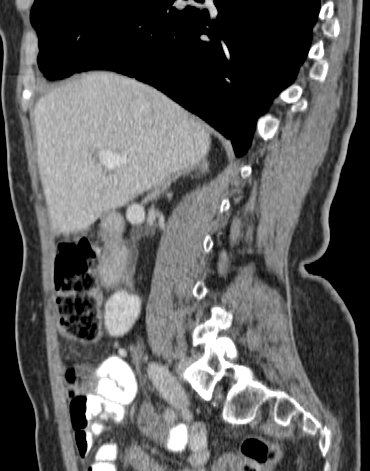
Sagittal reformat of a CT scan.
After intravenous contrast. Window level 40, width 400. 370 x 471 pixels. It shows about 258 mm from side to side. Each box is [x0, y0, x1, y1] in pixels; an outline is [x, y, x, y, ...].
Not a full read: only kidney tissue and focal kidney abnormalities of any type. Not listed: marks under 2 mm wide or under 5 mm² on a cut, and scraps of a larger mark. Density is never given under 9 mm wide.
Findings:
Right kidney tissue: [102, 291, 141, 335].
No lesion is recorded in the right kidney on this cut.